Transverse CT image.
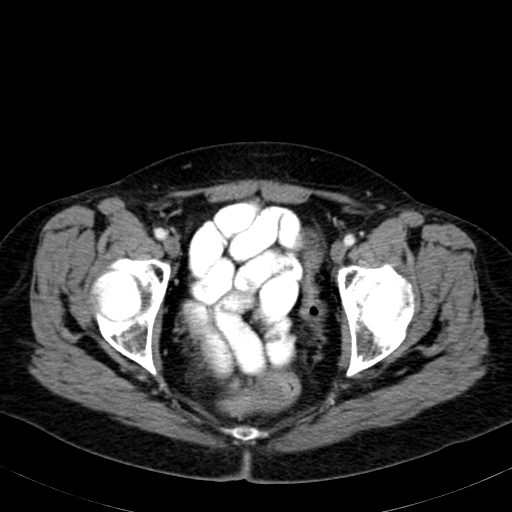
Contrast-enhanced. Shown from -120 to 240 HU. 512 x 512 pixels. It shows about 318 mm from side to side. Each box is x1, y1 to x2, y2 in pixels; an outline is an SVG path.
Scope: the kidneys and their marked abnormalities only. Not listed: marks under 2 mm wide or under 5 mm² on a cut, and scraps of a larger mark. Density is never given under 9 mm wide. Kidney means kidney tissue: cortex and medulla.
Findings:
No kidney is on this slice, which lies about 17 cm below the level of the kidneys.